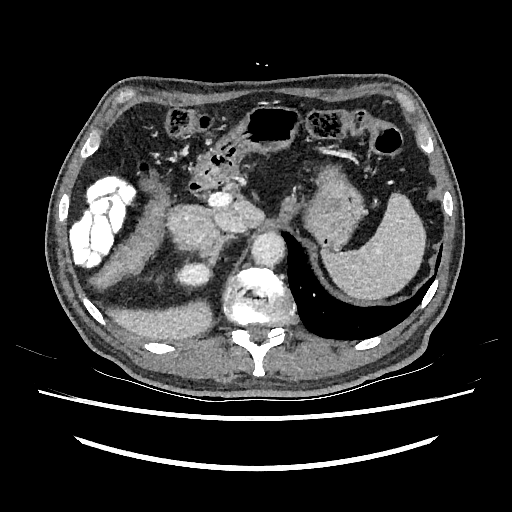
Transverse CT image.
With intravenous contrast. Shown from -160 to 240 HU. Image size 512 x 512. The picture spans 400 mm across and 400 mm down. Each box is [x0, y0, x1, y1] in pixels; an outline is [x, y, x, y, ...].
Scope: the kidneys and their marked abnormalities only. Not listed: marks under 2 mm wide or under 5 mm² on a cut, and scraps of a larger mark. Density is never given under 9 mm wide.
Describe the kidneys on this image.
The right renal parenchyma is at [173, 260, 215, 290]; the slice crosses its upper pole. The left kidney is not seen on this cut.
No focal abnormality is marked in the right kidney on this image.